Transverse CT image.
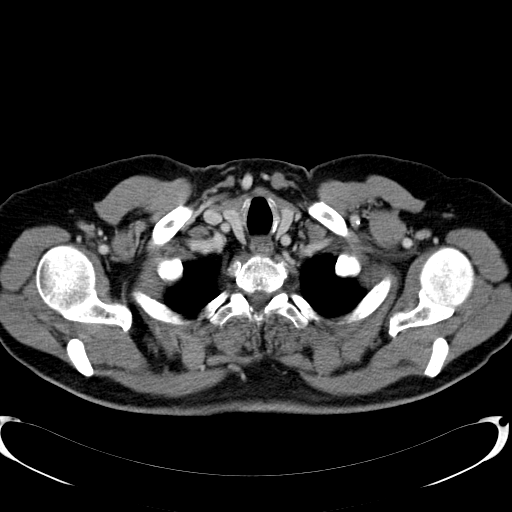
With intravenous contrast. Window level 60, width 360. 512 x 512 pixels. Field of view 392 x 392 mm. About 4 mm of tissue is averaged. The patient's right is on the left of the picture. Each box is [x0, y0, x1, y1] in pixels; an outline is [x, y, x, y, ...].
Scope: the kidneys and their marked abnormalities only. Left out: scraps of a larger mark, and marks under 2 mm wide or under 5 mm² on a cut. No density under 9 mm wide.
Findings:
This slice is about 26 cm above the level of the kidneys and shows no kidney.